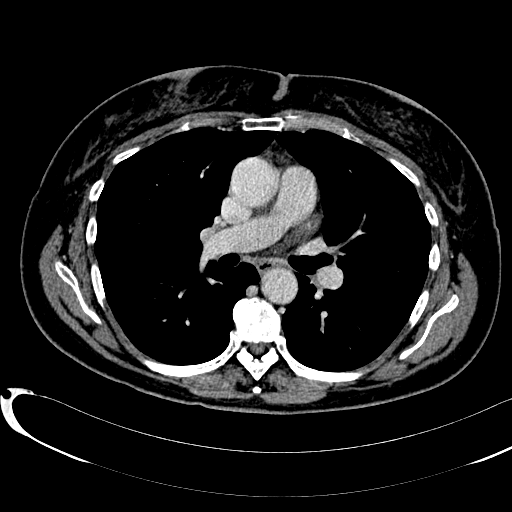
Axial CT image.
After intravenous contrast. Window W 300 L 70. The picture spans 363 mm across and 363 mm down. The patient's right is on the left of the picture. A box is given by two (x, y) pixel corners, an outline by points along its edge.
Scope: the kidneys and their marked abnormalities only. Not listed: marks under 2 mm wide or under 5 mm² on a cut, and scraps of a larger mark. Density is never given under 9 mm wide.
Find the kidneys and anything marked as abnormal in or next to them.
No kidney is on this slice, which lies about 14 cm above the level of the kidneys.